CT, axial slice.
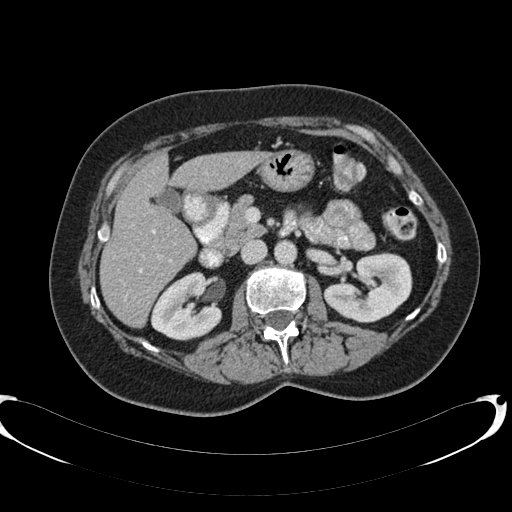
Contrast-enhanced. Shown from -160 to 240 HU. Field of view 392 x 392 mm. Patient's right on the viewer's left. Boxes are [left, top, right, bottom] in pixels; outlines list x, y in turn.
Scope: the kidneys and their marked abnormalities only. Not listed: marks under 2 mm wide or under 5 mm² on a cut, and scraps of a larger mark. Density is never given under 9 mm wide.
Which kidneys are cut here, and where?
Right kidney tissue: outline [193, 273, 201, 273, 204, 276, 206, 283, 205, 291, 201, 295, 189, 296, 185, 300, 183, 307, 192, 307, 193, 314, 195, 315, 202, 308, 214, 306, 221, 310, 222, 318, 219, 320, 219, 324, 205, 336, 189, 338, 188, 340, 178, 340, 177, 338, 168, 337, 164, 333, 159, 332, 153, 327, 152, 314, 154, 308, 159, 298, 165, 293, 168, 287, 173, 285, 175, 282, 181, 280, 185, 276, 188, 276, 189, 274]; the slice crosses its mid portion. Left kidney tissue: outline [384, 253, 391, 253, 392, 255, 400, 256, 408, 263, 410, 269, 410, 294, 408, 299, 396, 311, 391, 315, 382, 317, 377, 321, 364, 323, 341, 315, 339, 312, 329, 306, 327, 301, 325, 300, 324, 291, 329, 286, 337, 285, 338, 283, 345, 283, 346, 285, 354, 286, 357, 289, 358, 295, 361, 299, 367, 298, 371, 291, 378, 287, 381, 284, 381, 281, 383, 280, 379, 277, 375, 276, 360, 277, 357, 270, 358, 261, 363, 259, 364, 257, 383, 255].
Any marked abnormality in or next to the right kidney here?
No. No lesion is recorded in the right kidney on this cut.
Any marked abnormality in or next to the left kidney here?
No. No lesion is recorded in the left kidney on this cut.